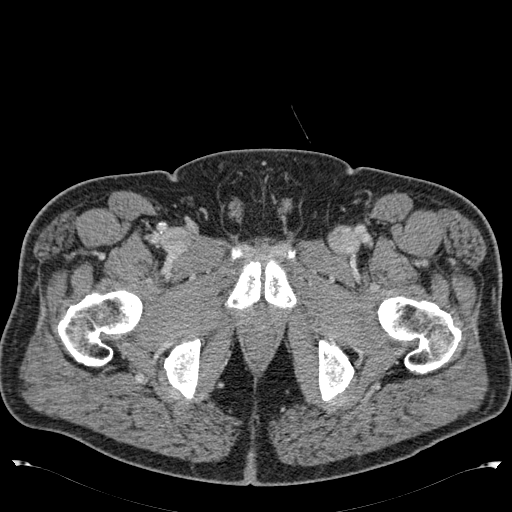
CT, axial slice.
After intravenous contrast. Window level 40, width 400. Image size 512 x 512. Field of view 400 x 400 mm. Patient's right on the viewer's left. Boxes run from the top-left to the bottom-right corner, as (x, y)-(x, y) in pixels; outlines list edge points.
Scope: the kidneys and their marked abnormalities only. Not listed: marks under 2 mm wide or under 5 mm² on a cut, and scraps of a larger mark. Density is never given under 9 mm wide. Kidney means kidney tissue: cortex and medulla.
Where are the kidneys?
The slice lies below the level of the kidneys, by about 21 cm; no kidney tissue is cut.
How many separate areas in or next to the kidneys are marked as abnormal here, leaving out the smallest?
None.